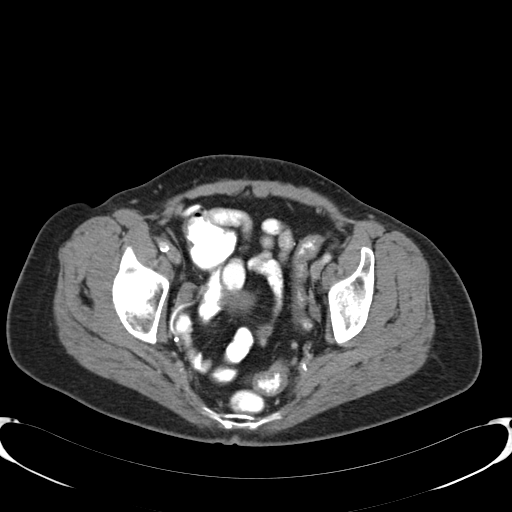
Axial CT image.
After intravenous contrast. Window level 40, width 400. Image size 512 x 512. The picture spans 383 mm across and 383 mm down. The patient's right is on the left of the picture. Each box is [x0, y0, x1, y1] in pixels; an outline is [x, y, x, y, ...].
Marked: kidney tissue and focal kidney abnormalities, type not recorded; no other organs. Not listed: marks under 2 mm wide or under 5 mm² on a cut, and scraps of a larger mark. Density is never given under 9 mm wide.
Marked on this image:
The slice lies below the level of the kidneys, by roughly 13 cm; no kidney tissue is cut.